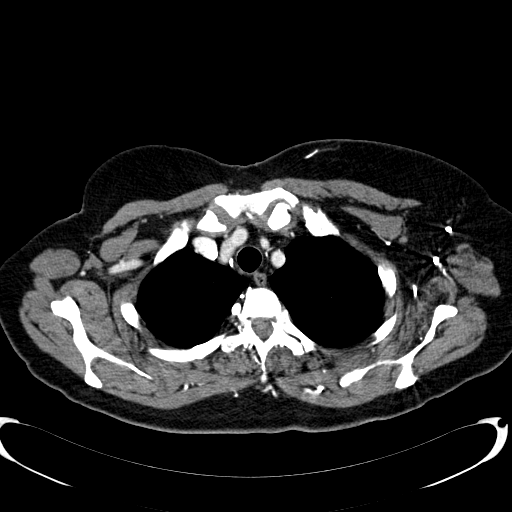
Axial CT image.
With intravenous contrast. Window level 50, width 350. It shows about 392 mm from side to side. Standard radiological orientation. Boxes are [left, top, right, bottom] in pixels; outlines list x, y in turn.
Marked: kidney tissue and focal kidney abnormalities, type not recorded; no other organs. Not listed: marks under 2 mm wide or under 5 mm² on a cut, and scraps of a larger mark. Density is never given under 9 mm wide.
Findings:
The slice lies above the level of the kidneys, by roughly 25 cm; no kidney tissue is cut.